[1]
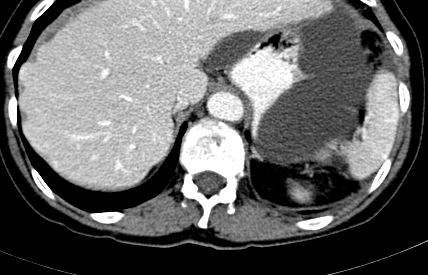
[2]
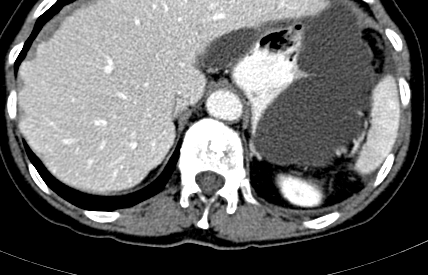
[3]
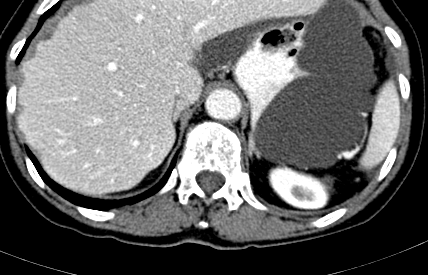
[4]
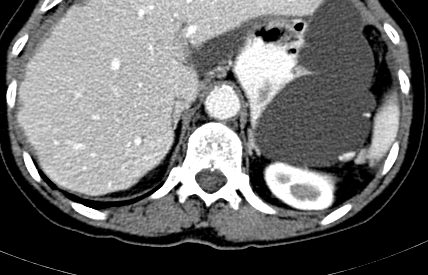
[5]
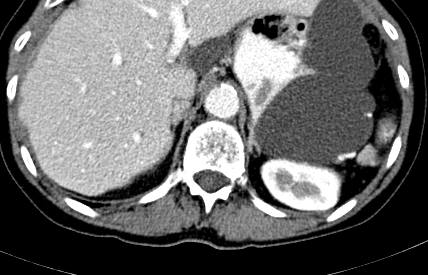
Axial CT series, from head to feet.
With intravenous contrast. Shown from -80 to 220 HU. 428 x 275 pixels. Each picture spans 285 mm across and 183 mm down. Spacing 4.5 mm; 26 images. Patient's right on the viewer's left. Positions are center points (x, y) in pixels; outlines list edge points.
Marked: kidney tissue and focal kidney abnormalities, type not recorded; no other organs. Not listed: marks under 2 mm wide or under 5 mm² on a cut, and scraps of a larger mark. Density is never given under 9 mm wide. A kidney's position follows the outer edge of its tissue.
The left kidney comes into view on image 1. On image 4, left kidney center (299, 186). Images 1 to 5: no focal lesion recorded.
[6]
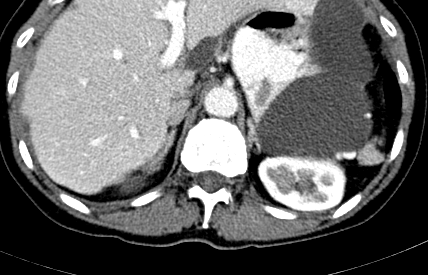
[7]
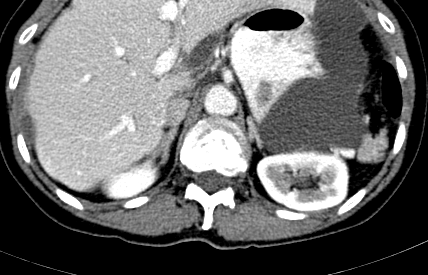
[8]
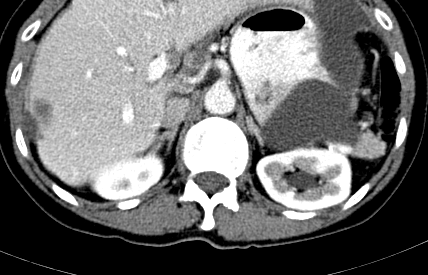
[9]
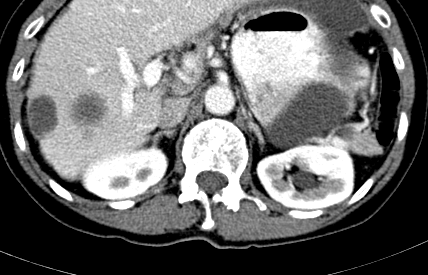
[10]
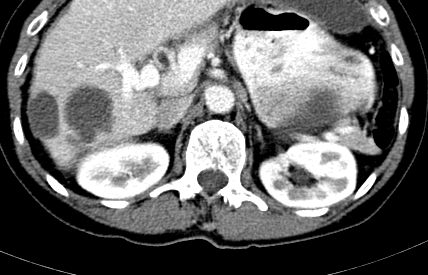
Right kidney: first seen on image 7. On image 7, right kidney center (131, 181) and left kidney center (302, 182). No focal lesion is marked on images 6 to 10.
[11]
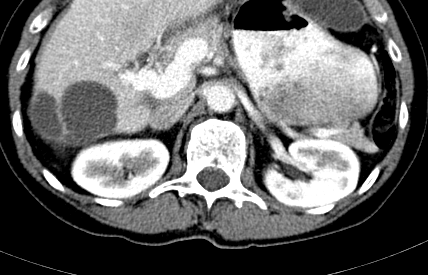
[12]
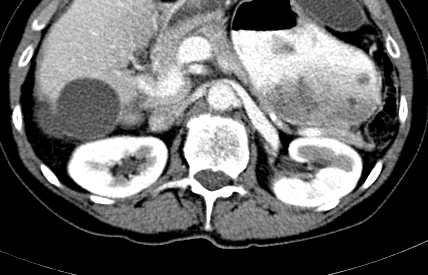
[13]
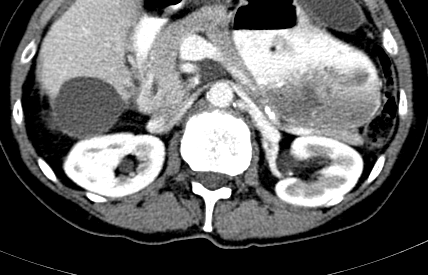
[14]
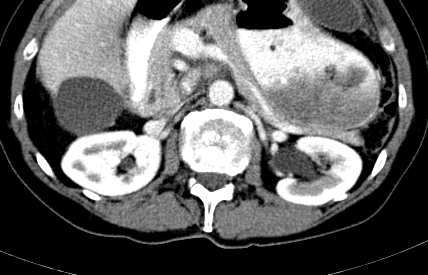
Image 13: right kidney center (115, 165) and left kidney center (319, 171). No focal lesion is marked on images 11 to 14.
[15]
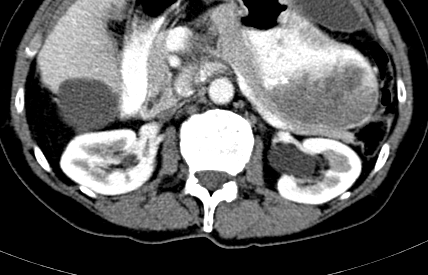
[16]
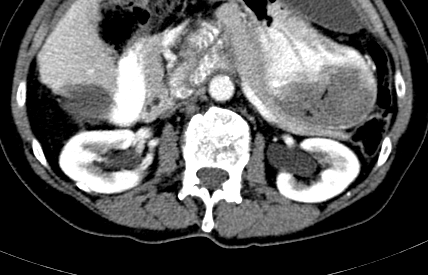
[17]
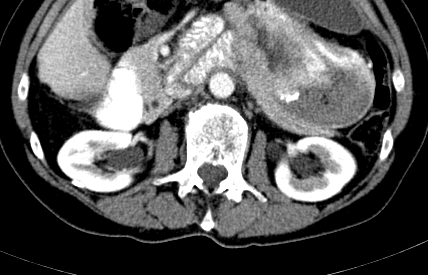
Image 15: right kidney center (106, 162) and left kidney center (319, 171). No focal lesion is marked on images 15 to 17.
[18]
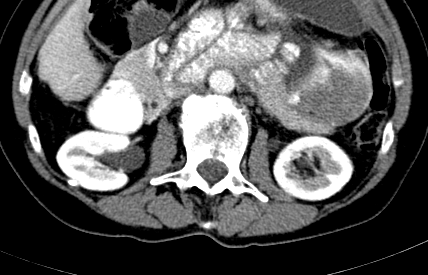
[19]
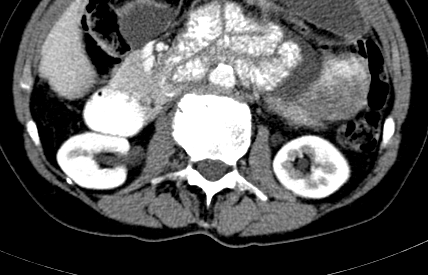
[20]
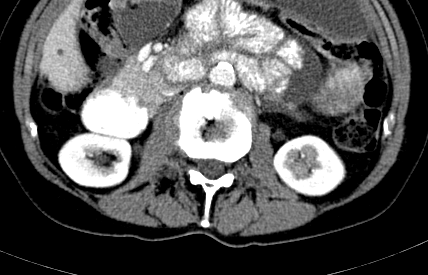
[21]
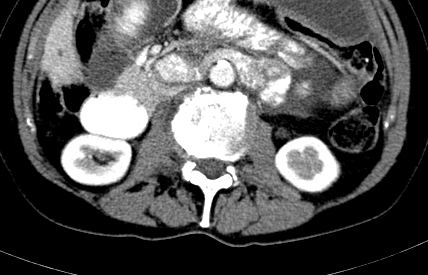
Image 19: right kidney center (92, 161) and left kidney center (311, 167). No focal lesion is marked on images 18 to 21.
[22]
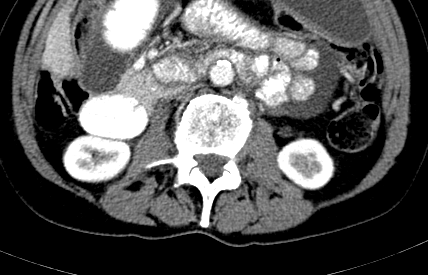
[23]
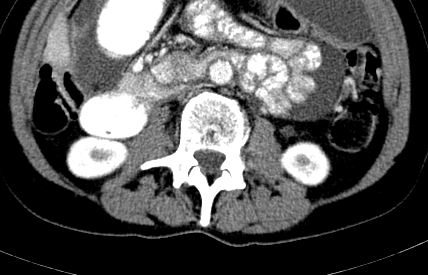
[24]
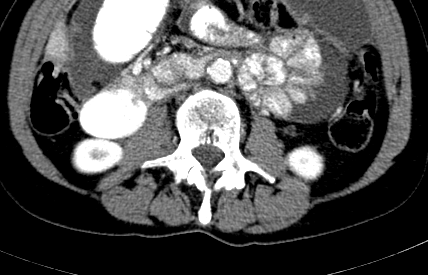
On image 22, right kidney center (97, 159) and left kidney center (306, 164). Images 22 to 24: no focal lesion recorded.
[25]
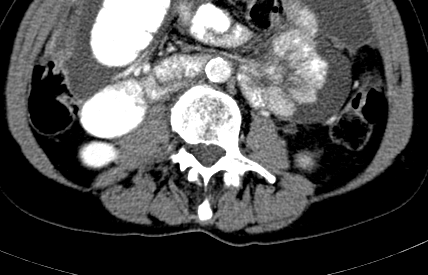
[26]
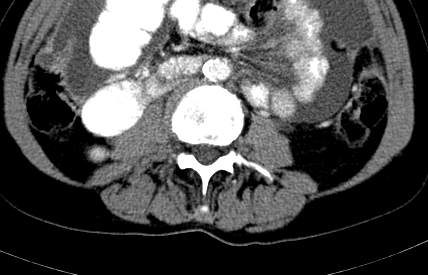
No focal lesion is marked on images 25 to 26. Left kidney: last seen on image 25. The right kidney ends on image 25.
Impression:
The right kidney measures about 10 cm from pole to pole (tissue volume about 110 mL), with no marked focal lesions.
Left kidney: about 11 cm long, about 140 mL of kidney tissue, no marked focal lesions.